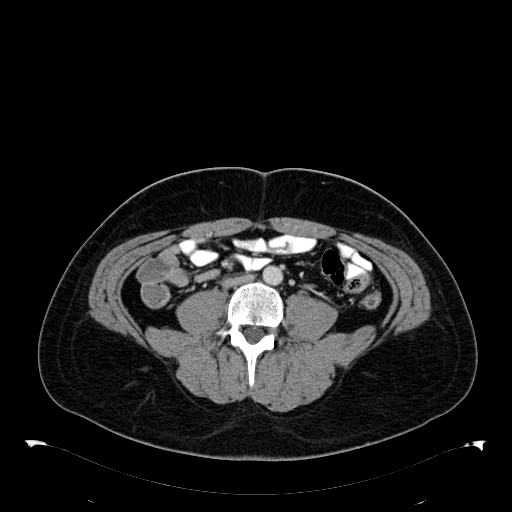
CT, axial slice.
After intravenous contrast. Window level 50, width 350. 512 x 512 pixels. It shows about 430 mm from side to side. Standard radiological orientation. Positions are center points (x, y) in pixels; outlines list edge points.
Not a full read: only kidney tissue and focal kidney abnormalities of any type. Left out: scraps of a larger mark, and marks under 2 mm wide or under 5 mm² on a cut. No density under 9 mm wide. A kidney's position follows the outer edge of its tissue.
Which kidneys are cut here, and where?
This slice is roughly 4 cm below the level of the kidneys and shows no kidney.
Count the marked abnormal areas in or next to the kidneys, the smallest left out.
None.